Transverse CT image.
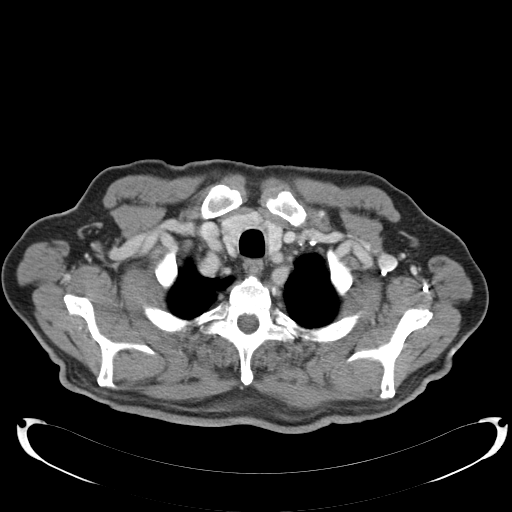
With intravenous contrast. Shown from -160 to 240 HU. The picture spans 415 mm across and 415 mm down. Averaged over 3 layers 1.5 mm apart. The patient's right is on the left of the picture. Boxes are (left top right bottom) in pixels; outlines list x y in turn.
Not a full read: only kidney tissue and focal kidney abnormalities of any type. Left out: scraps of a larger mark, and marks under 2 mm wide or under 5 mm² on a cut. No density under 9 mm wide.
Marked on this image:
No kidney is on this slice, which lies roughly 29 cm above the level of the kidneys.